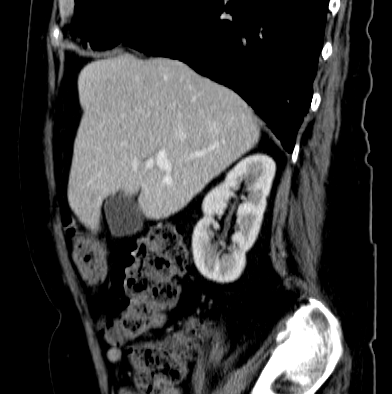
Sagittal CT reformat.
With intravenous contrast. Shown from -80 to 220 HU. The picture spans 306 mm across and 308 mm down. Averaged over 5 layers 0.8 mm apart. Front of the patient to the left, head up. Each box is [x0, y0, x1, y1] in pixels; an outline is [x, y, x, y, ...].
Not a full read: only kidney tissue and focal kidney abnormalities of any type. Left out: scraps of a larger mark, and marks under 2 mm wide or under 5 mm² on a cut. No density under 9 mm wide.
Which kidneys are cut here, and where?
The right renal parenchyma is at [190, 151, 278, 286].
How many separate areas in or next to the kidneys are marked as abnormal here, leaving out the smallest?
None to list on this cut.